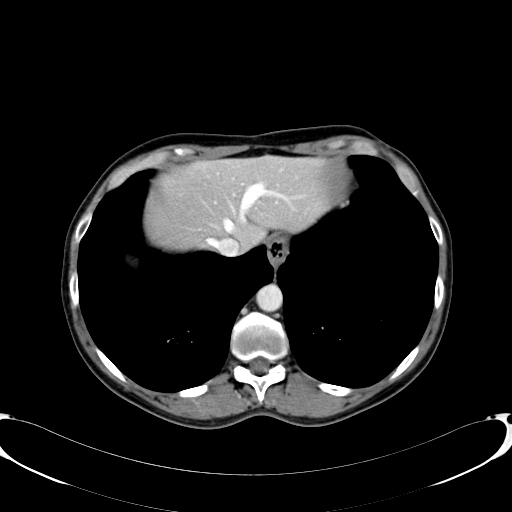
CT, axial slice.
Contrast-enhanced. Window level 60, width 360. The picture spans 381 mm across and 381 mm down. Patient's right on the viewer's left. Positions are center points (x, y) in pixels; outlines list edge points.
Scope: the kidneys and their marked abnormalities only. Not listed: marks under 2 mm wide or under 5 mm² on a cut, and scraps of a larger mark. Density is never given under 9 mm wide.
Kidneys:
The slice lies above the level of the kidneys, by roughly 3 cm; no kidney tissue is cut.